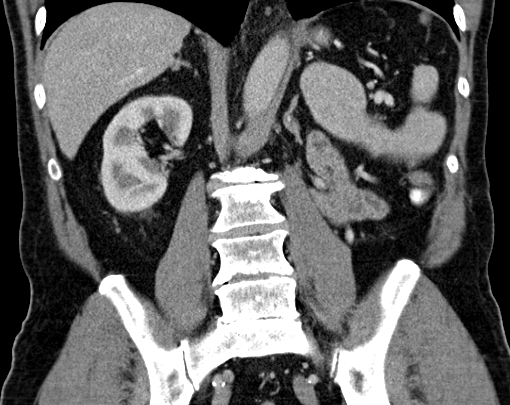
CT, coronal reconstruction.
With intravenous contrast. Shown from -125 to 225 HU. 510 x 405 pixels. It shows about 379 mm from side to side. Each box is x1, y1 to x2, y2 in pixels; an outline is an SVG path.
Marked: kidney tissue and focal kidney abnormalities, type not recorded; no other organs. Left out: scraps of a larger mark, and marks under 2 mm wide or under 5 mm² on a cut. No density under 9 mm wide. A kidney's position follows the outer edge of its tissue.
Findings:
Right kidney tissue: outline M147 96H169L183 99L191 108L192 127L187 140L182 145L177 144L174 139L169 135L170 133L168 130L155 119L148 120L138 130L139 137L147 154V160L161 163L162 165L158 168L160 169H164L167 171L166 189L164 194L157 203L149 209L141 212H121L110 204L104 192L102 184L101 168L104 158V134L108 126L114 119V117L123 107L135 99Z. The left renal fossa holds no kidney.
No abnormality is recorded in the right kidney on this cut.